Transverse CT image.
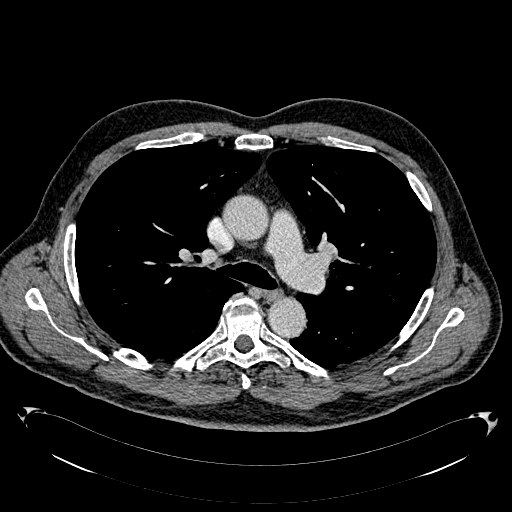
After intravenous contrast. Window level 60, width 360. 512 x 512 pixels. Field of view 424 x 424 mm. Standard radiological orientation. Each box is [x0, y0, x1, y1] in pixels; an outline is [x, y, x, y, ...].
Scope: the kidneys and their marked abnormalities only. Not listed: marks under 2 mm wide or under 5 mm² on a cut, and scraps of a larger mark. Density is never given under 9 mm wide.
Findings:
This slice is roughly 17 cm above the level of the kidney and shows no kidney.